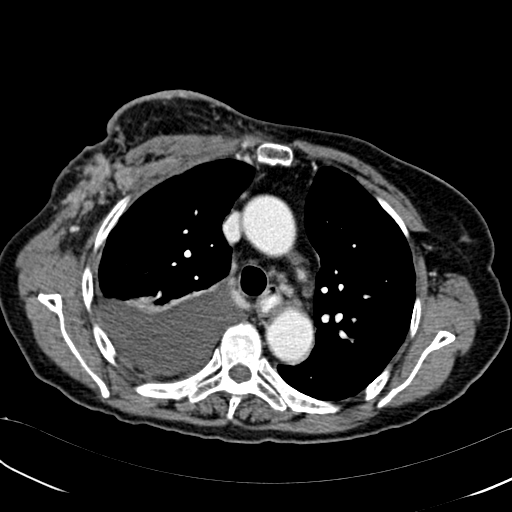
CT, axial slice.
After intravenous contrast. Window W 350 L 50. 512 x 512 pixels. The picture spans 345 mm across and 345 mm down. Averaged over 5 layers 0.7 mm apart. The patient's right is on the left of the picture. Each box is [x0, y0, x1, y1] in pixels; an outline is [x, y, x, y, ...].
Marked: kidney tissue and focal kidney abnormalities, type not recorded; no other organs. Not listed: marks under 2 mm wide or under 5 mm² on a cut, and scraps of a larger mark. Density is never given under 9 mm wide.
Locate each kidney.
No kidney is on this slice, which lies roughly 16 cm above the level of the kidney.
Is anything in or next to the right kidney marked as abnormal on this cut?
No.
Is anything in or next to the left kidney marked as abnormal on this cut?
No.